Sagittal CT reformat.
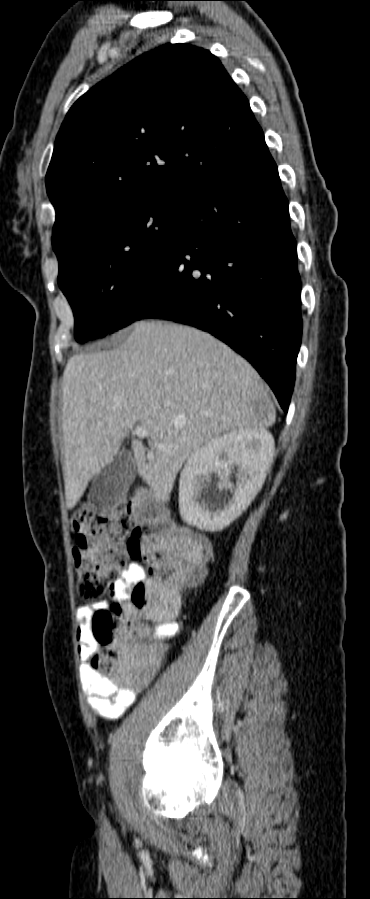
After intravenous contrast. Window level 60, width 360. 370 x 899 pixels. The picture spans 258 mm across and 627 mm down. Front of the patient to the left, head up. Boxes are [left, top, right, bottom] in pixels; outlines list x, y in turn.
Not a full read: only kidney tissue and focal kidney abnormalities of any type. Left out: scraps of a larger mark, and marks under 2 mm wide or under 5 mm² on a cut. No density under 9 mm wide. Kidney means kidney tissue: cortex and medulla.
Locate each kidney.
Right kidney tissue: outline [236, 428, 264, 428, 272, 433, 273, 442, 275, 444, 275, 453, 272, 459, 271, 466, 265, 477, 265, 481, 262, 485, 262, 488, 256, 494, 248, 509, 244, 510, 239, 518, 230, 523, 222, 531, 199, 531, 195, 527, 187, 523, 180, 516, 179, 484, 183, 467, 192, 454, 196, 450, 205, 445, 208, 441, 215, 437, 220, 437, 227, 432, 231, 432].
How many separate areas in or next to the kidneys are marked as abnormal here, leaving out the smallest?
None.
No focal lesion is recorded in the right kidney on this cut.